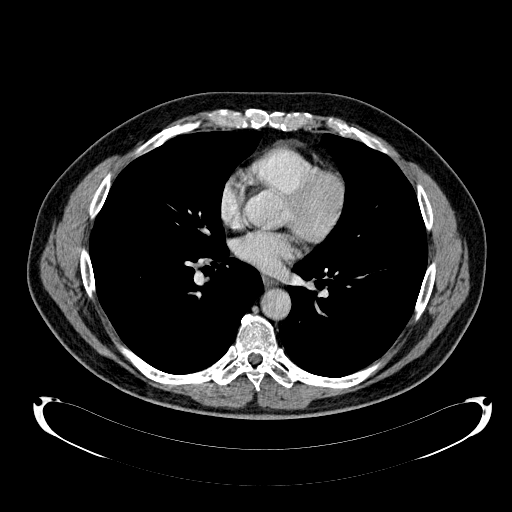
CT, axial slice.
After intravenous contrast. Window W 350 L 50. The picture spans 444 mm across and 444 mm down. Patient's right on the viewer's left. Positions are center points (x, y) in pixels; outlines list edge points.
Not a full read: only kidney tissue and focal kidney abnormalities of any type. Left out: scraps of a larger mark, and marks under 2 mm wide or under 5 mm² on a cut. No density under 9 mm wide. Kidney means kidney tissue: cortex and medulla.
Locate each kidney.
No kidney is on this slice, which lies roughly 14 cm above the level of the kidneys.
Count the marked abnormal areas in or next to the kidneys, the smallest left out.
None.